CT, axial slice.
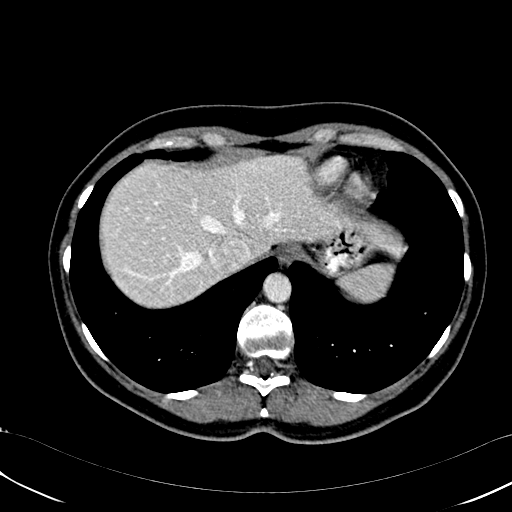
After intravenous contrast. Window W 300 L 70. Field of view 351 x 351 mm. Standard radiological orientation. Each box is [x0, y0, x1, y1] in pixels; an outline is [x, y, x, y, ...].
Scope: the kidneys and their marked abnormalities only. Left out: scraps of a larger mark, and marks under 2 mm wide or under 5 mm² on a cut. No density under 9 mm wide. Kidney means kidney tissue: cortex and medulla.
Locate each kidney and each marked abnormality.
This slice is less than 3 cm above the level of the kidneys and shows no kidney.